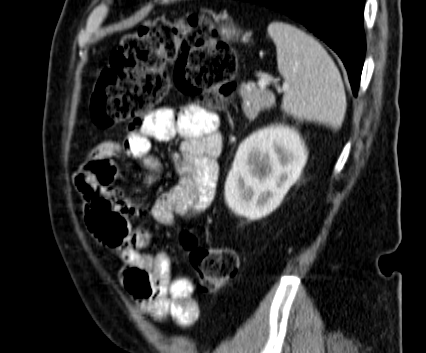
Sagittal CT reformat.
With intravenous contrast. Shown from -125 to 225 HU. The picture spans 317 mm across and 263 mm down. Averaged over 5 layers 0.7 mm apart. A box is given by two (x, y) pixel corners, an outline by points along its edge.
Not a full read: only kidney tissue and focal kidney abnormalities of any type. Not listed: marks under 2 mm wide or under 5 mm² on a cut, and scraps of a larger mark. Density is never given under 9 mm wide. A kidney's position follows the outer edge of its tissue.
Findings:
Left kidney tissue: outline (270, 126) (286, 126) (295, 129) (299, 133) (300, 137) (305, 144) (307, 151) (307, 161) (299, 180) (288, 191) (281, 204) (265, 218) (259, 220) (248, 220) (246, 218) (238, 216) (227, 206) (225, 199) (226, 179) (241, 143) (249, 135) (257, 130).
The left kidney shows no marked focal lesion here.